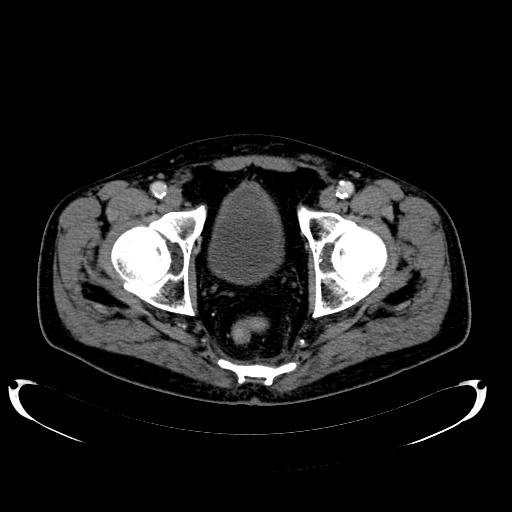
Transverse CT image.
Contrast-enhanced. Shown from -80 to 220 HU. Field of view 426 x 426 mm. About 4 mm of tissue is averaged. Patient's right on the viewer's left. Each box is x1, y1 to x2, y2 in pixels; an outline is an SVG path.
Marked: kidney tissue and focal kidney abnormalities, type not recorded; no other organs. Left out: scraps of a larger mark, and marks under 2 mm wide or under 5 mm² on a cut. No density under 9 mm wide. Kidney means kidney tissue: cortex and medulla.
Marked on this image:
This slice is about 15 cm below the level of the kidneys and shows no kidney.